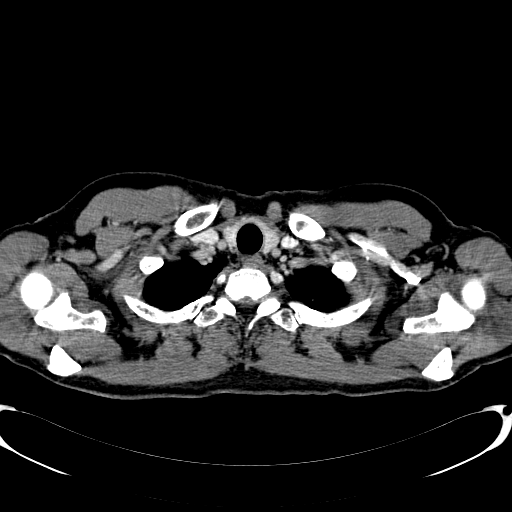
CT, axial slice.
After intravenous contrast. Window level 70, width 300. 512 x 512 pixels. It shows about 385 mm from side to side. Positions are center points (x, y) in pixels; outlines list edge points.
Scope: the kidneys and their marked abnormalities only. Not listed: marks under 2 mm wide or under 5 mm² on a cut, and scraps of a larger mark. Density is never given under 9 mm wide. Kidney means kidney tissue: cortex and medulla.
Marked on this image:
This slice is about 30 cm above the level of the kidneys and shows no kidney.